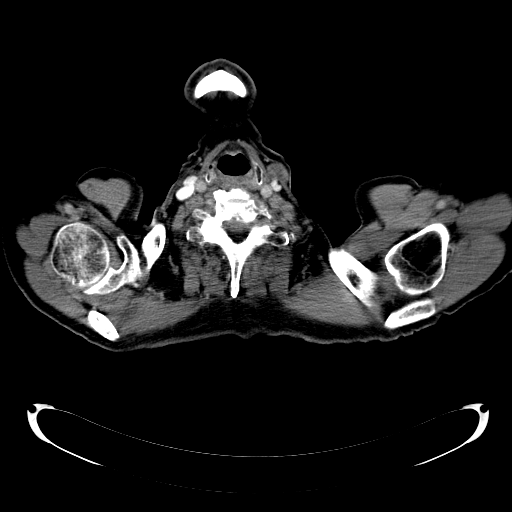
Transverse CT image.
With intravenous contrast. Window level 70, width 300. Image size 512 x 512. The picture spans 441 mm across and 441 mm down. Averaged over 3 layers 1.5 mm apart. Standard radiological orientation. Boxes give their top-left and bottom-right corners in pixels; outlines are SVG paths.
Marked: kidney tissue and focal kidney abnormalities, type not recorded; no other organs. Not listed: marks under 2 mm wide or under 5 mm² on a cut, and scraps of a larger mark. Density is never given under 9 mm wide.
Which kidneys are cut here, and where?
This slice is roughly 28 cm above the level of the kidneys and shows no kidney.
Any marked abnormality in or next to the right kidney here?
No.
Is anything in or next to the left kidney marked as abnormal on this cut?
No.